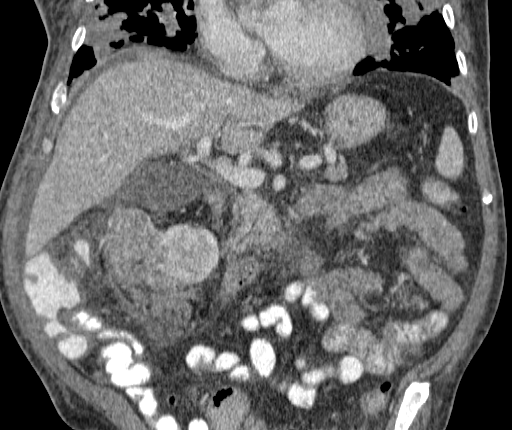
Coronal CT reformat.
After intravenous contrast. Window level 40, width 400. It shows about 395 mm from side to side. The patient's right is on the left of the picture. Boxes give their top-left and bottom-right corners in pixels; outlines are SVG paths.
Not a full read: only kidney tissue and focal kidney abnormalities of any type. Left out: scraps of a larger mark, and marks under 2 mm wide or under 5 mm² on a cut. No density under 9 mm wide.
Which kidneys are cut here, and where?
Right kidney tissue: in two parts, outline M174 226L202 227L212 235L215 238L219 251V262L217 265H214L215 260L208 257L205 254L207 252L206 251H186L181 255L178 251H171L169 249H162L159 247L158 246L160 243L170 240L169 237L164 231Z and x1=192 y1=266 x2=215 y2=291. No left kidney on this image.
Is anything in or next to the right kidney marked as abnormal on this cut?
Yes. 104 mm lesion of the right kidney, outline M125 208H136L138 210H143L150 216L152 220L151 222L156 226V230L159 233H166L170 237V241L162 243L159 246L160 247L164 249H171L173 251H180L182 255L184 251H207L206 253L210 257L216 259L214 263L215 266L209 271V276L204 280H200L195 287V289L199 294H205L198 298L192 304L193 307L191 311L180 312L187 321V325H166V328L164 329H149L144 325L140 323H144L146 322L145 321H141L134 317H128L124 315L123 311H126L127 306L132 304L129 300L133 299L130 298L129 295L124 292L121 288H118L116 286L113 288L107 287L109 282L115 277V276L113 274H109L108 270L111 269L106 268L108 265L104 260L105 249L107 247L104 244V239L106 236L104 230L111 228L108 227L110 225L106 223L110 219L112 212L114 210H123Z; about 55 HU inside, hypodense to the adjacent parenchyma (100 HU).
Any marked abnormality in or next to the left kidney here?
No.